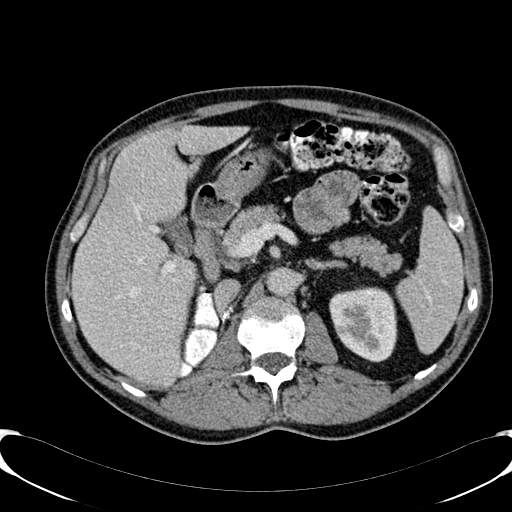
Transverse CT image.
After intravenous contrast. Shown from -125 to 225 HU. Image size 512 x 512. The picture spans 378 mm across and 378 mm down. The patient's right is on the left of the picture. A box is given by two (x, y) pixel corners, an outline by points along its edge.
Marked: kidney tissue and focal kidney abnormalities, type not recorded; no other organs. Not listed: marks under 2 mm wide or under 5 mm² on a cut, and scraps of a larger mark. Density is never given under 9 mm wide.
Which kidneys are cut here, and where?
No right kidney on this image. Left kidney tissue: outline (355, 290) (382, 291) (389, 296) (392, 302) (395, 315) (394, 345) (387, 355) (388, 358) (384, 359) (381, 362) (369, 361) (349, 349) (344, 342) (341, 342) (341, 340) (338, 338) (337, 330) (334, 327) (334, 322) (331, 316) (331, 300) (333, 300) (339, 294) (350, 293), at the level of its upper pole.
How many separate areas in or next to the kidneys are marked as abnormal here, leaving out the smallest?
One.
- Focal lesion of the left kidney, at (346, 324)-(352, 333); only its edge is cut here.